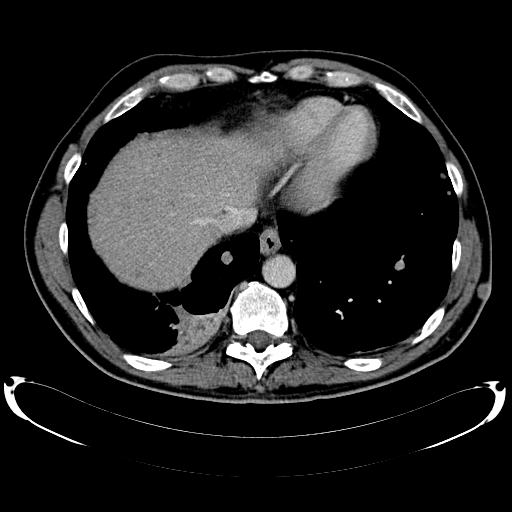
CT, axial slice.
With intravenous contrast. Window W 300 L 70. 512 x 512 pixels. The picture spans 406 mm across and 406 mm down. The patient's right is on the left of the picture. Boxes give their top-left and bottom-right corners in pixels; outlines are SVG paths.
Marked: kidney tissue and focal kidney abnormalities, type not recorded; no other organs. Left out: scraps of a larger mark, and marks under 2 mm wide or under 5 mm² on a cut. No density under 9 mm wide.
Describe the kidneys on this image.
This slice is roughly 6 cm above the level of the kidneys and shows no kidney.